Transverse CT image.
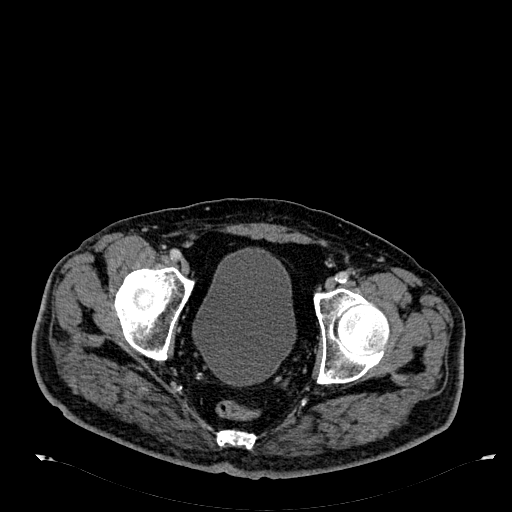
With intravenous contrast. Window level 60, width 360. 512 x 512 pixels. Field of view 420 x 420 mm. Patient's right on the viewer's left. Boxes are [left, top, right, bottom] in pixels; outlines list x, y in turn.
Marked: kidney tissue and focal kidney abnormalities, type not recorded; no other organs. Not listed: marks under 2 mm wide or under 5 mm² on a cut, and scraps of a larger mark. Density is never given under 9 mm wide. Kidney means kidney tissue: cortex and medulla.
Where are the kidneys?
This slice is about 17 cm below the level of the kidneys and shows no kidney.
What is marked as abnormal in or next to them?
None.